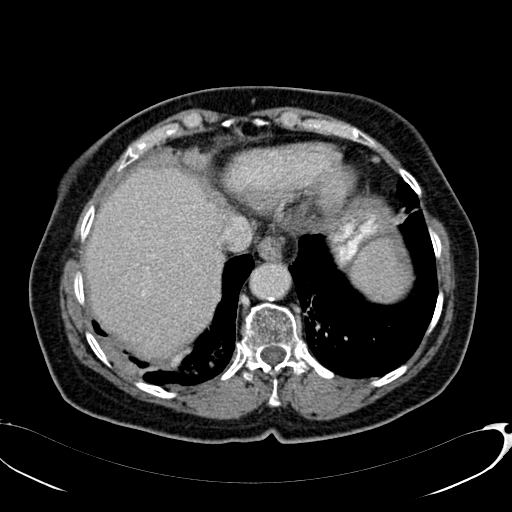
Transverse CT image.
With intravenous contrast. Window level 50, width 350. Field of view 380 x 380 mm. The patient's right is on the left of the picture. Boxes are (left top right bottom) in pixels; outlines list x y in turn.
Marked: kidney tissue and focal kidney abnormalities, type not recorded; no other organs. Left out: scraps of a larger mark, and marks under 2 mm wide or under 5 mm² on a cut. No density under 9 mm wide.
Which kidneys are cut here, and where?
The slice lies above the level of the kidneys, by roughly 5 cm; no kidney tissue is cut.
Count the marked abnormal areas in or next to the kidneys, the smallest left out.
None.